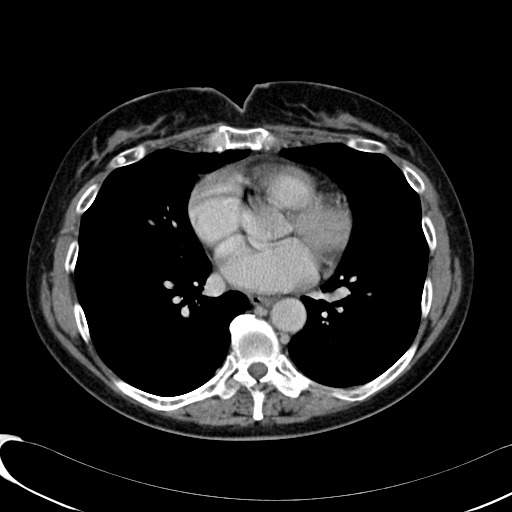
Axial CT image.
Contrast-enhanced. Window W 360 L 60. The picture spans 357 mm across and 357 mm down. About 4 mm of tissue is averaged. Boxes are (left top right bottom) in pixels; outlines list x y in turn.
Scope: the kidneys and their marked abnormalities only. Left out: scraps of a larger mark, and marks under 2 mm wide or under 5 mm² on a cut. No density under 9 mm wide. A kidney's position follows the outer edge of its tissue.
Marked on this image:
The slice lies above the level of the kidneys, by roughly 10 cm; no kidney tissue is cut.